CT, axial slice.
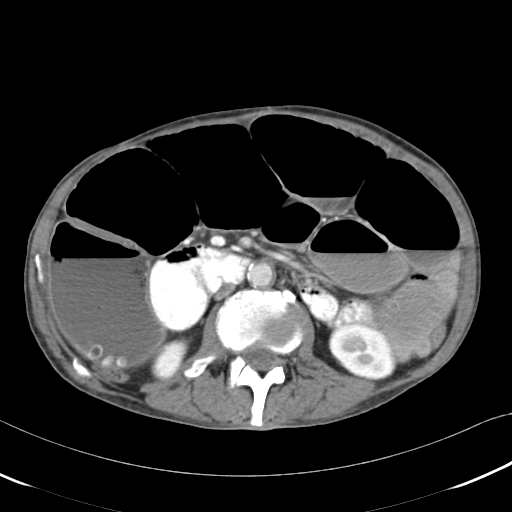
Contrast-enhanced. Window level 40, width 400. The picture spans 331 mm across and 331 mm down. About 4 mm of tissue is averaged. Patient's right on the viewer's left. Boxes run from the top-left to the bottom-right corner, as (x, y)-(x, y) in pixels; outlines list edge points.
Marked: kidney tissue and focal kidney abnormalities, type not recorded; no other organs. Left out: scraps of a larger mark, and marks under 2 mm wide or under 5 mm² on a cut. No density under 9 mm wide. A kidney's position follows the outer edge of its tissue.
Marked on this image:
Right kidney tissue: (154, 342)-(186, 379); the slice crosses its lower pole. Left kidney (328, 324)-(395, 380); the slice crosses its lower pole.
No focal abnormality is marked in either kidney on this image.